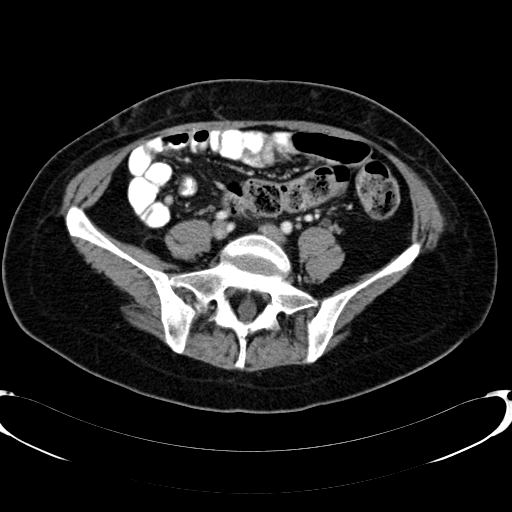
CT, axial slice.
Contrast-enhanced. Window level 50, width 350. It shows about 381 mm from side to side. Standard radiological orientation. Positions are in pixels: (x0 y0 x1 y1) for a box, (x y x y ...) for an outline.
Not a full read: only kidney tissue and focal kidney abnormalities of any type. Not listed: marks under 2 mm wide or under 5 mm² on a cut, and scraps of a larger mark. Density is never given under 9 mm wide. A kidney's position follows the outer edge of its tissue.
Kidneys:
This slice is roughly 5 cm below the level of the kidneys and shows no kidney.